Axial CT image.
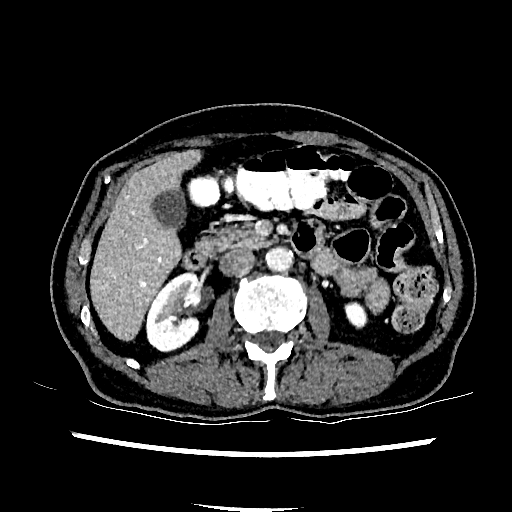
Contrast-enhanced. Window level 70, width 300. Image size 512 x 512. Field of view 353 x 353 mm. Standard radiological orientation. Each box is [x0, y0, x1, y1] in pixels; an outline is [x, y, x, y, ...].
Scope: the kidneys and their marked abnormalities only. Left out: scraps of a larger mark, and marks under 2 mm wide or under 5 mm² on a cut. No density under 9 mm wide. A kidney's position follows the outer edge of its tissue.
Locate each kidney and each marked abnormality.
The right renal parenchyma is at [144, 271, 201, 353], cut through its middle third. The left renal parenchyma is at [343, 300, 369, 330]; the slice crosses its lower third.
No focal abnormality is marked in either kidney on this image.